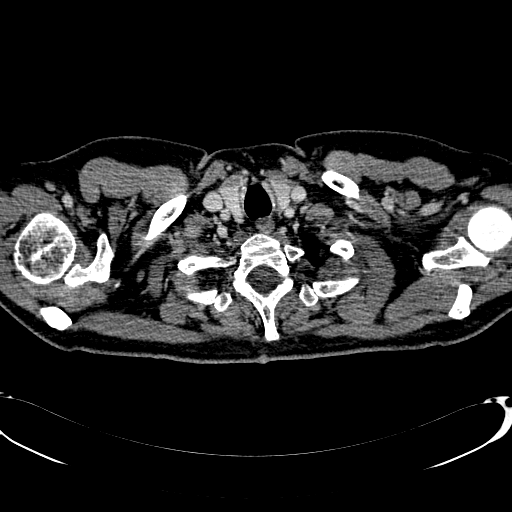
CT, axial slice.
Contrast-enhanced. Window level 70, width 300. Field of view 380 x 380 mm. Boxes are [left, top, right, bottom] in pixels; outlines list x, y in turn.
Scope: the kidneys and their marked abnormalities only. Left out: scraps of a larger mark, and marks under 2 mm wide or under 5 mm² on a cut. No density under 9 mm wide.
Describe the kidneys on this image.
No kidney is on this slice, which lies roughly 24 cm above the level of the kidneys.